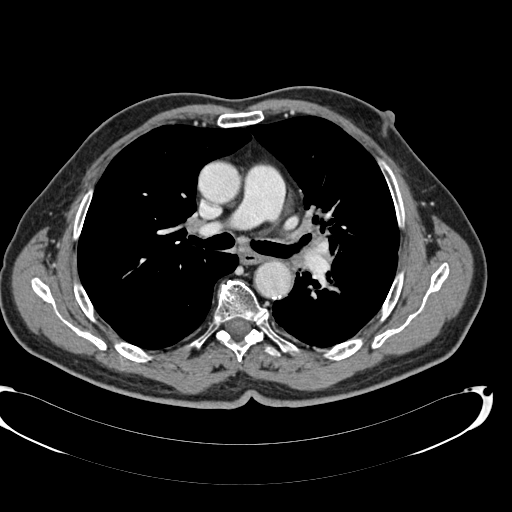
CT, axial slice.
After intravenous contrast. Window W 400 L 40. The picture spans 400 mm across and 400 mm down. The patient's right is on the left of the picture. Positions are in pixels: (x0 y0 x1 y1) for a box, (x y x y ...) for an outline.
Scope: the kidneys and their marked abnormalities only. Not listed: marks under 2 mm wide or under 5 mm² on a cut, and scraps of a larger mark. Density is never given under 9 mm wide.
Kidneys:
This slice is about 18 cm above the level of the kidney and shows no kidney.